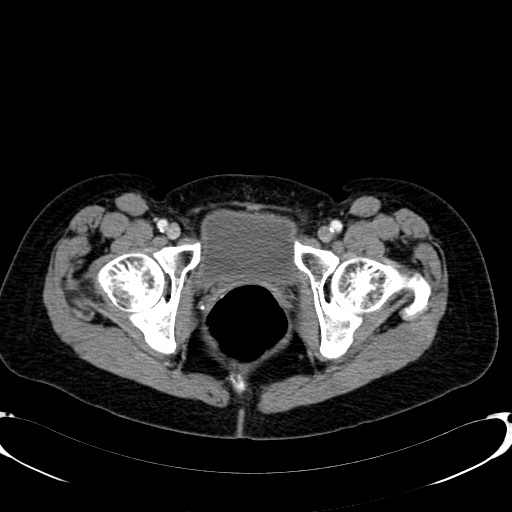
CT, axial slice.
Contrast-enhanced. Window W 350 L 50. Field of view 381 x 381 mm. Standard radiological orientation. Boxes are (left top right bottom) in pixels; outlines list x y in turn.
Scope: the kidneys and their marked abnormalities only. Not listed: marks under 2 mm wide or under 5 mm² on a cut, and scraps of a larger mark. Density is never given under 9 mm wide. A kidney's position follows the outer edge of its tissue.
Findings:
This slice is roughly 19 cm below the level of the kidneys and shows no kidney.